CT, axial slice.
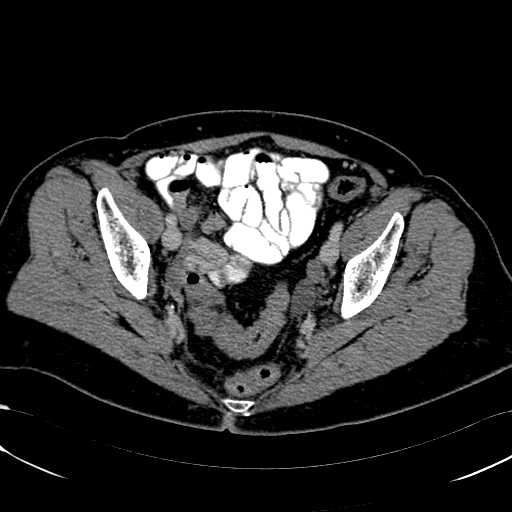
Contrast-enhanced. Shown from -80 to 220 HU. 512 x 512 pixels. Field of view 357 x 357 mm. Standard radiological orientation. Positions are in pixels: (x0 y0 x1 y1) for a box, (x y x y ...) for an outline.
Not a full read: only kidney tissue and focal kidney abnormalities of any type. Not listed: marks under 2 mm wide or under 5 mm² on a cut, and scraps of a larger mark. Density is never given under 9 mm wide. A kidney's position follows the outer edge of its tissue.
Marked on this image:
No kidney is on this slice, which lies about 9 cm below the level of the kidneys.